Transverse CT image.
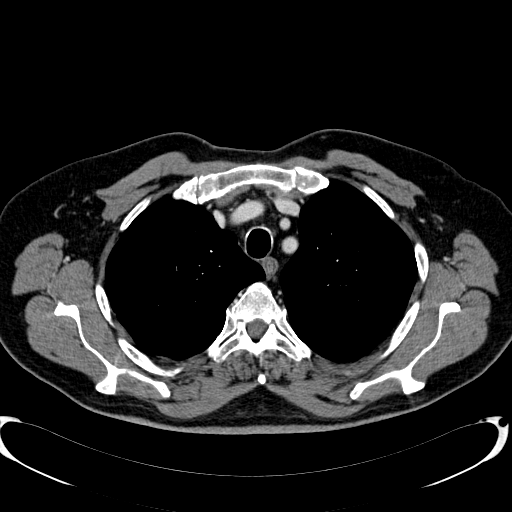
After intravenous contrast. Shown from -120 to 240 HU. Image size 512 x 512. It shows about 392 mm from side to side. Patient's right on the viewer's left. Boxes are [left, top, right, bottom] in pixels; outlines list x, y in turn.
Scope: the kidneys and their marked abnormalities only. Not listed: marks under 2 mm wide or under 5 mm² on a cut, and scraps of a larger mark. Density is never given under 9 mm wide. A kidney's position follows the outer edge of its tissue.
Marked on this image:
This slice is about 22 cm above the level of the kidneys and shows no kidney.